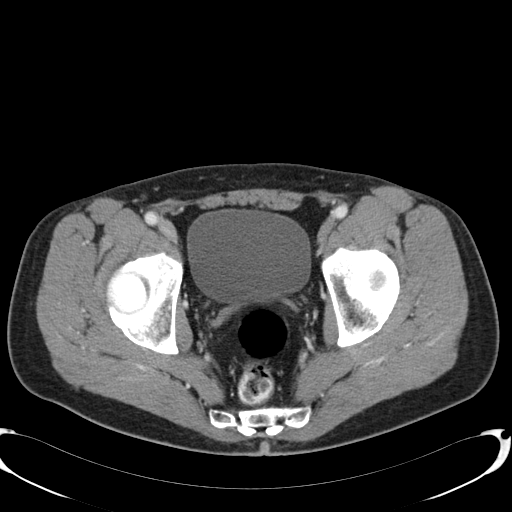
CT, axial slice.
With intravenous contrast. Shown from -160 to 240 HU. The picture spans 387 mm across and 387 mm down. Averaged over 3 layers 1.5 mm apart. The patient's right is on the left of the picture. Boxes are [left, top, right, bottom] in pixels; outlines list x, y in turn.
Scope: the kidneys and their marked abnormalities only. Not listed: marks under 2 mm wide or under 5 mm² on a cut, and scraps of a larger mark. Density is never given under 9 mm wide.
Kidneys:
No kidney is on this slice, which lies roughly 20 cm below the level of the kidney.